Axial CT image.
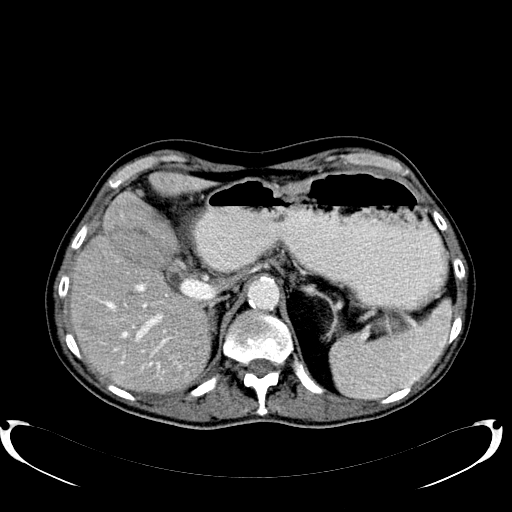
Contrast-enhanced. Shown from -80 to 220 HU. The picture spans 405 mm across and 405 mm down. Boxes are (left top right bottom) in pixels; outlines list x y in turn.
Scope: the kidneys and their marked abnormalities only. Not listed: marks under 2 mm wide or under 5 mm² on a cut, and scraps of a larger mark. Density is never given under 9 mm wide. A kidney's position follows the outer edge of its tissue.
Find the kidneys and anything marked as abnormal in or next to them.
The slice lies above the level of the kidney, by less than 3 cm; no kidney tissue is cut.